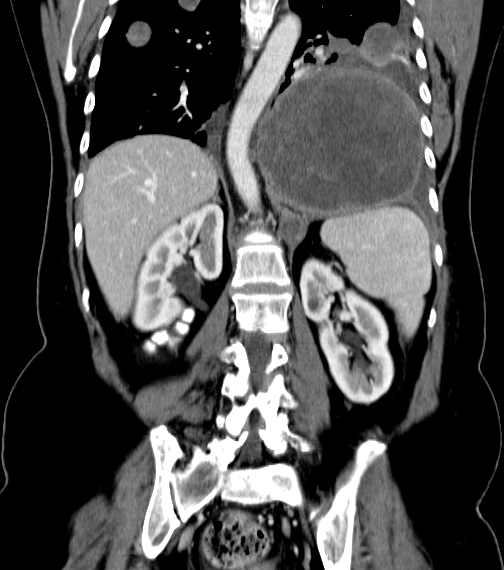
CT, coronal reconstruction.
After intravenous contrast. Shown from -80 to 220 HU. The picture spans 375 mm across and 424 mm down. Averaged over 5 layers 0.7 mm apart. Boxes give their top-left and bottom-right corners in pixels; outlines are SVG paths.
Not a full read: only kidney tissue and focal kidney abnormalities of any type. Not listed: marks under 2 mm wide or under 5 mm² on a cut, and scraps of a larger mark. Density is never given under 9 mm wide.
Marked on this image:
The right renal parenchyma is at x1=131 y1=202 x2=226 y2=333. Left kidney x1=298 y1=258 x2=396 y2=405.
No focal abnormality is marked in either kidney on this image.